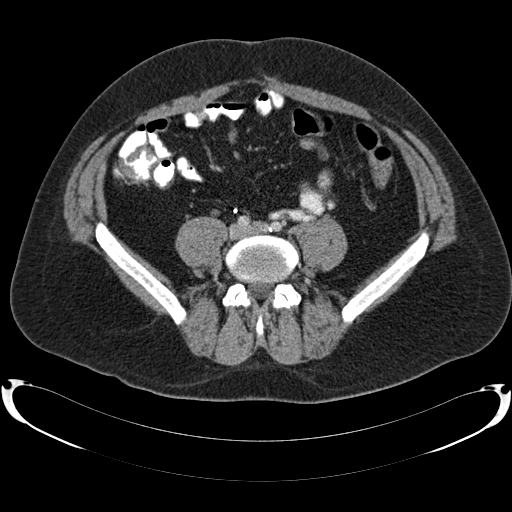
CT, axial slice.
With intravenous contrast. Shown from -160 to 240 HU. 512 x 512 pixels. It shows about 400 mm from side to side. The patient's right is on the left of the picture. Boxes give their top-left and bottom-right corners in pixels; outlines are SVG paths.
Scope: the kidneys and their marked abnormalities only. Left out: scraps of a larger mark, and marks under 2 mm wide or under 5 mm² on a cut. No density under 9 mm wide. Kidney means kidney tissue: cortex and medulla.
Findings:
The slice lies below the level of the kidneys, by about 5 cm; no kidney tissue is cut.